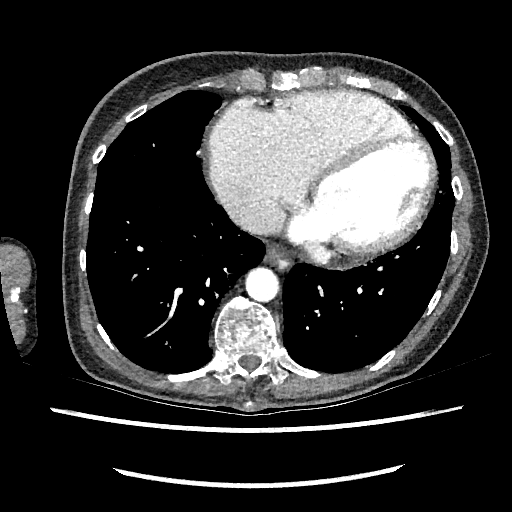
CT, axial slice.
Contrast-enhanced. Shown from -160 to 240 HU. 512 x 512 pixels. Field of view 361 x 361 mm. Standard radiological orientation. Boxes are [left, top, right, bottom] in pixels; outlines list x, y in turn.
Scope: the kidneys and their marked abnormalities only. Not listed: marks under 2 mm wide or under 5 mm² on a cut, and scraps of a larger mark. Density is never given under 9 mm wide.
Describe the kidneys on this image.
This slice is roughly 3 cm above the level of the kidneys and shows no kidney.